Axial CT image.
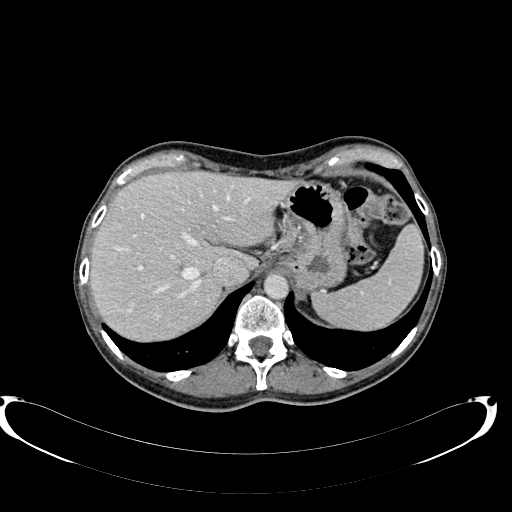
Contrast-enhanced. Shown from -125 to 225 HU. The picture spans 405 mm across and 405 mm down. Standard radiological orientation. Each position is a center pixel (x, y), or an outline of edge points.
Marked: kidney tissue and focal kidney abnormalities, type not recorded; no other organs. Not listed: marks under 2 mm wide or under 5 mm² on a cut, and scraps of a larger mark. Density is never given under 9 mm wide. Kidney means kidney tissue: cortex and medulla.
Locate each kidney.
No kidney is on this slice, which lies less than 3 cm above the level of the kidney.
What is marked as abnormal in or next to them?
None.